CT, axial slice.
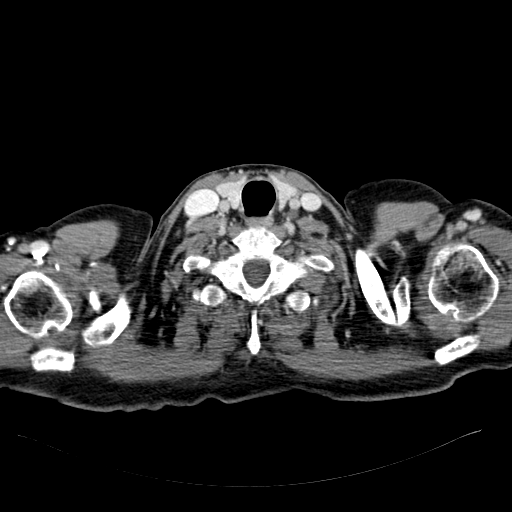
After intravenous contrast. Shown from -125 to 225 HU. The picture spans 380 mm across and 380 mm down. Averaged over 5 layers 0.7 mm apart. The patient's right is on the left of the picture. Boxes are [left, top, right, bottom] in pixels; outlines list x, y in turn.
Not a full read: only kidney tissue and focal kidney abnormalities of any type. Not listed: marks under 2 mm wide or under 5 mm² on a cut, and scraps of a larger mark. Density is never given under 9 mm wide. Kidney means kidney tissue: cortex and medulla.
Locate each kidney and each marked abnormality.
No kidney is on this slice, which lies roughly 27 cm above the level of the kidneys.